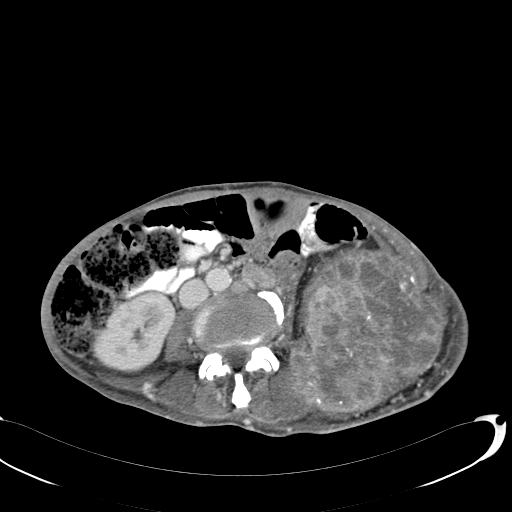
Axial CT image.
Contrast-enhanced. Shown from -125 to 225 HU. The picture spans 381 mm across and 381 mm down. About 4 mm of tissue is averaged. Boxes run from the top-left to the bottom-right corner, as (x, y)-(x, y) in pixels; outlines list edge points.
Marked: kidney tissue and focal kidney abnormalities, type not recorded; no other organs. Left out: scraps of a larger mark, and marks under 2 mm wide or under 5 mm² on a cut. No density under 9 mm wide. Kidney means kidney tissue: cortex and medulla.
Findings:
Right kidney (94, 291)-(177, 371), cut through its lower third. The left kidney is not seen on this cut.
No lesion is recorded in the right kidney on this cut.